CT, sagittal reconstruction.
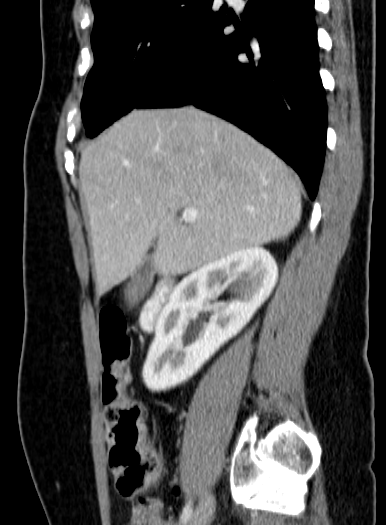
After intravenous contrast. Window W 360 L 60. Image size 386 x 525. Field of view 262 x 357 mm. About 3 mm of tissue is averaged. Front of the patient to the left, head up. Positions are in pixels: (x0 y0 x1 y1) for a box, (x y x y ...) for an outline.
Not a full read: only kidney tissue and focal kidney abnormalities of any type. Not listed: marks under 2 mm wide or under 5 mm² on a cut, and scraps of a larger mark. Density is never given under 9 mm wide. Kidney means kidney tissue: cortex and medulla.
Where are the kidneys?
Right kidney (140 245 280 393).
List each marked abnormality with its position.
No focal abnormality is marked in the right kidney on this image.